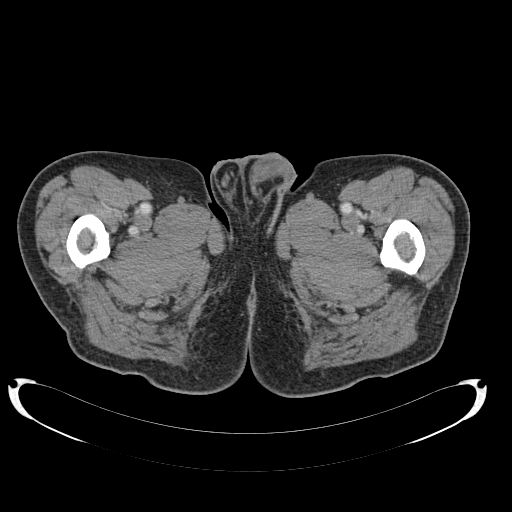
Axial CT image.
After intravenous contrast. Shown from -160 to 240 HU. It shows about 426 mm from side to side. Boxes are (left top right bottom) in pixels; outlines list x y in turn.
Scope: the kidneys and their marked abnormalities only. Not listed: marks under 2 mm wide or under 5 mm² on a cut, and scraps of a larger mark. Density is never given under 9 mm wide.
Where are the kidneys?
This slice is roughly 25 cm below the level of the kidneys and shows no kidney.
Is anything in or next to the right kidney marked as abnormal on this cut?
No.
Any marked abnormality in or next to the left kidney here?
No.